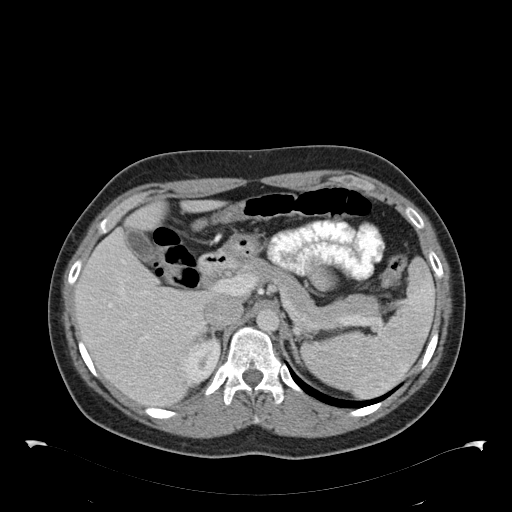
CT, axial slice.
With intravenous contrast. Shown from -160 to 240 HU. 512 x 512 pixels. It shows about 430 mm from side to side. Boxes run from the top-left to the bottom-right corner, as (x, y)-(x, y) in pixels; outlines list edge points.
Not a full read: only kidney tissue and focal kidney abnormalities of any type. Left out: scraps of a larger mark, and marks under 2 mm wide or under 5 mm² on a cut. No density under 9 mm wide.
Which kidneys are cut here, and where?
Right kidney (181, 339)-(221, 383), at the level of its upper third. No left kidney on this image.
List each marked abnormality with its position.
No abnormality is recorded in the right kidney on this cut.